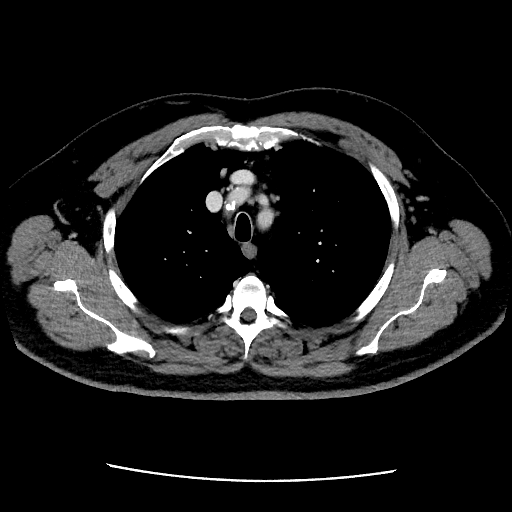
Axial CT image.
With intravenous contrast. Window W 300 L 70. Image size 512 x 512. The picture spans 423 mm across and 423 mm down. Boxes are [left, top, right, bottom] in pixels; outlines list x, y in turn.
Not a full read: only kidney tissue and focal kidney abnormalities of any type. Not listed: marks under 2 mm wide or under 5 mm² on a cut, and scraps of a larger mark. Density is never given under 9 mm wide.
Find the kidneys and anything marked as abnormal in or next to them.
No kidney is on this slice, which lies roughly 22 cm above the level of the kidneys.